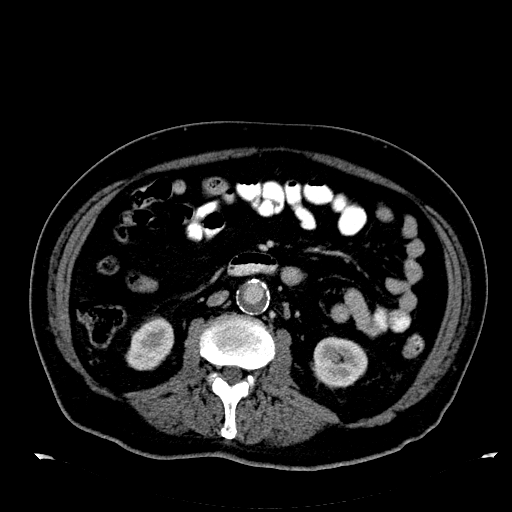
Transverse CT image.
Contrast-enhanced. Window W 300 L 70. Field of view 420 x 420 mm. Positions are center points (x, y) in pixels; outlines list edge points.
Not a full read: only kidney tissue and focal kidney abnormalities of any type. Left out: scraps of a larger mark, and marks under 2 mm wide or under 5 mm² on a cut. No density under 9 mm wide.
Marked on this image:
Right kidney tissue: outline (155, 317) (166, 319) (172, 325) (174, 335) (172, 349) (168, 353) (165, 360) (157, 367) (149, 369) (148, 371) (140, 371) (139, 369) (135, 369) (130, 366) (128, 363) (128, 350) (130, 344) (132, 343) (132, 336) (134, 332) (136, 332) (141, 325) (147, 322) (149, 319), cut through its lower pole. Left kidney tissue: outline (332, 336) (335, 338) (354, 341) (362, 347) (363, 350) (366, 352) (368, 358) (367, 371) (354, 384) (349, 386) (339, 386) (338, 388) (328, 386) (321, 382) (318, 379) (315, 372) (313, 371) (313, 354) (315, 353) (316, 346) (319, 341) (325, 338) (331, 338); the slice crosses its lower pole.
No focal abnormality is marked in either kidney on this image.